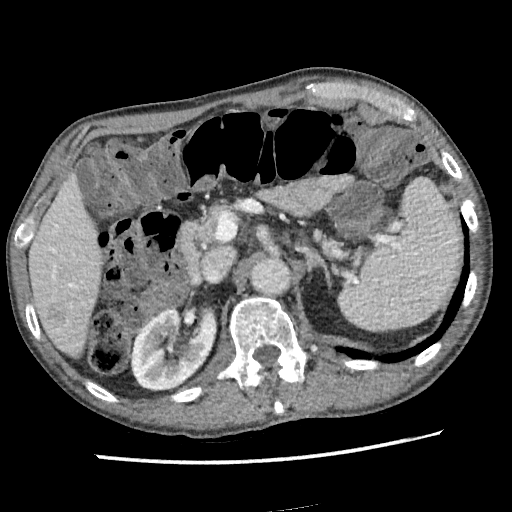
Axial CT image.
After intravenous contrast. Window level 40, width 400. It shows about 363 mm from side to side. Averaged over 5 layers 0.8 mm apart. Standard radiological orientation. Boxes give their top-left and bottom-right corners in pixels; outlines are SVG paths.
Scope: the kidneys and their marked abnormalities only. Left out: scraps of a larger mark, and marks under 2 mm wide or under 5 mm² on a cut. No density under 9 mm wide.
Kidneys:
Right kidney tissue: x1=130 y1=308 x2=217 y2=393, at the level of its mid portion. No left kidney on this image.